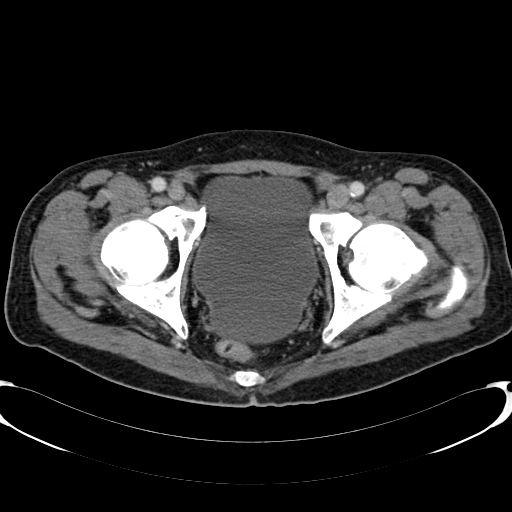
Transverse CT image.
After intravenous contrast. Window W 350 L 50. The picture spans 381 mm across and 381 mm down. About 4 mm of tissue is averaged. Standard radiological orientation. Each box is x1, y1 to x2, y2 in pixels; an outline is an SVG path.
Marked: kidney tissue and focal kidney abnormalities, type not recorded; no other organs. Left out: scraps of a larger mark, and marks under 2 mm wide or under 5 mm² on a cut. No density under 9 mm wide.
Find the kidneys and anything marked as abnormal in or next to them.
The slice lies below the level of the kidneys, by about 19 cm; no kidney tissue is cut.